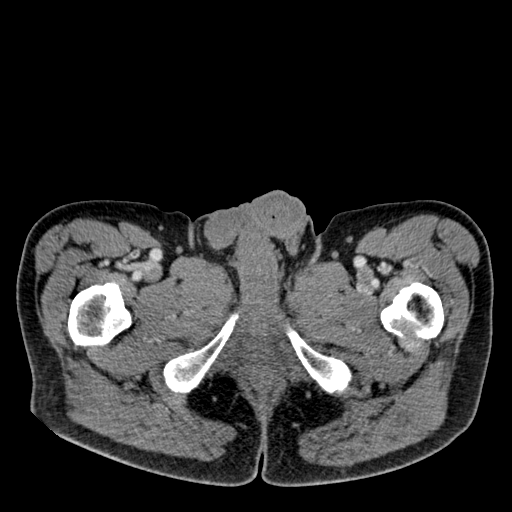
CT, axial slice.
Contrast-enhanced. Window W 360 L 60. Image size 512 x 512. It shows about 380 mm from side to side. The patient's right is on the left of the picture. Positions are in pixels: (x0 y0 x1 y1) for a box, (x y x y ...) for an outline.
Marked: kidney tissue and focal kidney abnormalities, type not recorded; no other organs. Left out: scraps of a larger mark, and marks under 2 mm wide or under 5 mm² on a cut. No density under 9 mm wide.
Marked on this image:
This slice is about 22 cm below the level of the kidney and shows no kidney.